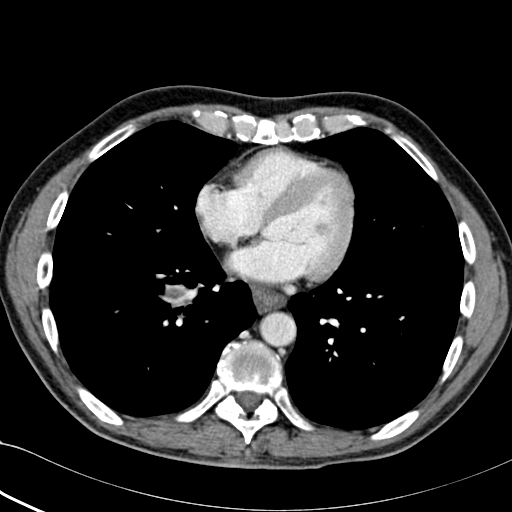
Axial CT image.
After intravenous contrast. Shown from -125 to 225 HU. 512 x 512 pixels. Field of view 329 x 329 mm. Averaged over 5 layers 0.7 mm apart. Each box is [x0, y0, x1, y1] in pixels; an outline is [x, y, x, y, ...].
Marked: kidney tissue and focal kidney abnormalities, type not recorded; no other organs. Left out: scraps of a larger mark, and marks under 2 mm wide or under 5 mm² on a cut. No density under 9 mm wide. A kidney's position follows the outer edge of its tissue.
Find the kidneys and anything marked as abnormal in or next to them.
The slice lies above the level of the kidney, by about 9 cm; no kidney tissue is cut.